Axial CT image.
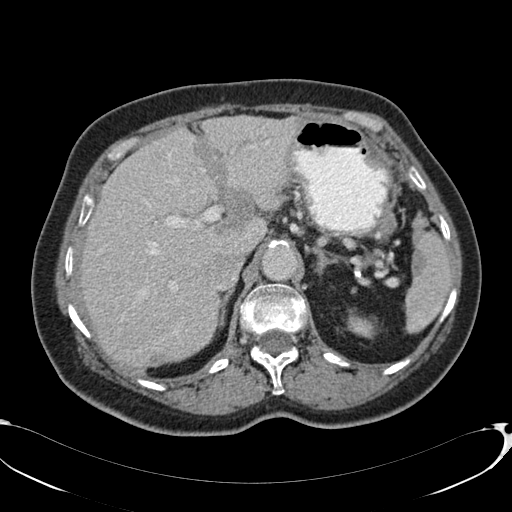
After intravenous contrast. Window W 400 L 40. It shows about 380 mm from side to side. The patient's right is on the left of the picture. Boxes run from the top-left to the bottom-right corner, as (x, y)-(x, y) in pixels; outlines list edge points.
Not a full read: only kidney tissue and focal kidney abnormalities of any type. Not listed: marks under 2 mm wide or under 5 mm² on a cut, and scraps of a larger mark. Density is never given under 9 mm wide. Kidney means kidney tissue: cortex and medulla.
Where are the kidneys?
The right kidney is not seen on this cut. The left renal parenchyma is at (350, 315)-(376, 339), cut through its upper pole.
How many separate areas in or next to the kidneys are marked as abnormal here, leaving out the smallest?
None.
No focal abnormality is marked in the left kidney on this image.